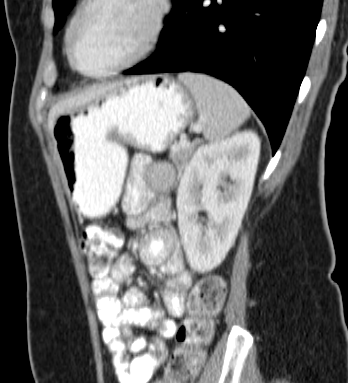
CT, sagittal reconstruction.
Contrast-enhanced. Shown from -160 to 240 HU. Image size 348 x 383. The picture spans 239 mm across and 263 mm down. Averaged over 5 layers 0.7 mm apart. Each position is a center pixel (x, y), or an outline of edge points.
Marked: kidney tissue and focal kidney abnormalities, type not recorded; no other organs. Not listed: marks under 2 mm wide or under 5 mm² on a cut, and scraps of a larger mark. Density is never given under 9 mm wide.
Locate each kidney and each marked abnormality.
Left kidney tissue: outline (243, 130) (250, 130) (256, 133) (261, 143) (258, 156) (258, 167) (252, 194) (247, 209) (245, 211) (240, 229) (238, 231) (237, 237) (222, 263) (218, 267) (209, 272) (198, 273) (190, 267) (180, 239) (177, 213) (178, 186) (183, 172) (197, 152) (200, 145) (222, 140) (232, 134).
No focal abnormality is marked in the left kidney on this image.